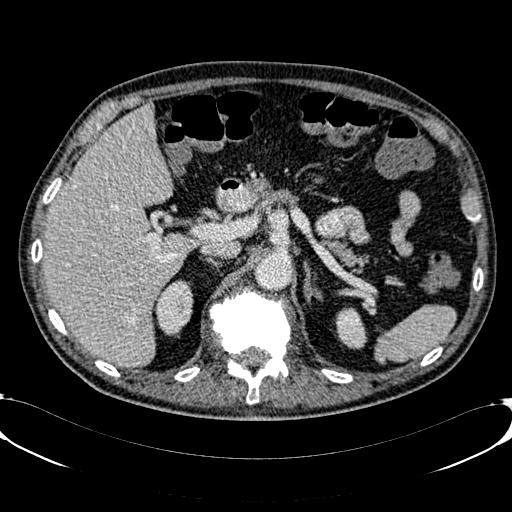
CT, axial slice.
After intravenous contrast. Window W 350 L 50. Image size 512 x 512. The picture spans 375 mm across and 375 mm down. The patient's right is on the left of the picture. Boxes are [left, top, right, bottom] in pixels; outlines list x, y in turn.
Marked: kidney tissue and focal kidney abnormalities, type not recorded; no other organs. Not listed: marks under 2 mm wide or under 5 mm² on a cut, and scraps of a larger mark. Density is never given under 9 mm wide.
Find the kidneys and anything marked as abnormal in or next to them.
Right kidney tissue: [155, 279, 195, 336]; the slice crosses its upper third. Left kidney [334, 307, 369, 350]; the slice crosses its upper third.
No focal abnormality is marked in either kidney on this image.